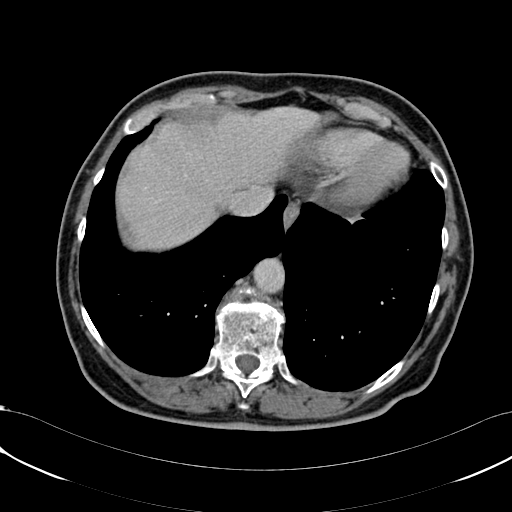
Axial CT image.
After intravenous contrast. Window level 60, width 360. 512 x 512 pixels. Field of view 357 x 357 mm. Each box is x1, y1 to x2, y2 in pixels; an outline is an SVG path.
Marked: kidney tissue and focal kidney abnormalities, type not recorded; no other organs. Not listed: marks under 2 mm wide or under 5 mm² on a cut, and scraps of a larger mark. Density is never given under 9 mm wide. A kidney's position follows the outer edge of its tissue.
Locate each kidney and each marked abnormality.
This slice is about 7 cm above the level of the kidneys and shows no kidney.